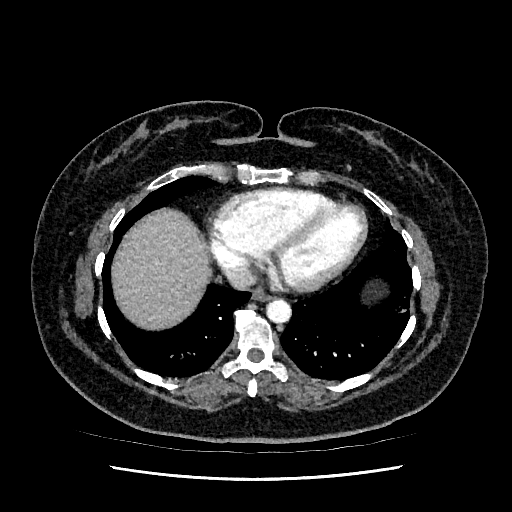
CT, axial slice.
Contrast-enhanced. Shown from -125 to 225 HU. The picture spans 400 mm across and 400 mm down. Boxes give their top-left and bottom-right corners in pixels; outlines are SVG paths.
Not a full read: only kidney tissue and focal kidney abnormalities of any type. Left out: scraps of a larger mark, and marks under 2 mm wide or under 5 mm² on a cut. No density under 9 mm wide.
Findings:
This slice is about 7 cm above the level of the kidneys and shows no kidney.